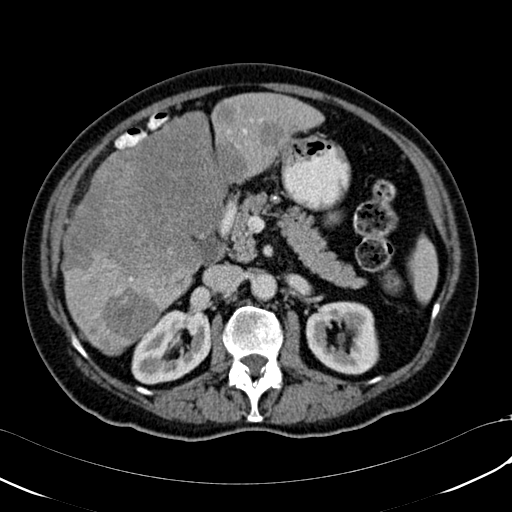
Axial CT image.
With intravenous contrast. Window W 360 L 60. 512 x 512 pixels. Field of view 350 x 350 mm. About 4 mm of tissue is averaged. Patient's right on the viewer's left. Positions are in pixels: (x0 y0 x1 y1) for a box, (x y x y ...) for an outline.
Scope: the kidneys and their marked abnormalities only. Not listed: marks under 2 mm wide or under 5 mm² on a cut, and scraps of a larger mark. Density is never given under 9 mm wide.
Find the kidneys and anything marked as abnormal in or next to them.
Right kidney tissue: outline (171 311 181 312 187 316 193 316 196 314 204 314 207 316 210 321 211 327 210 351 202 362 183 377 160 384 142 384 136 380 132 372 132 360 134 358 134 352 136 347 143 337 157 325 160 319). Left kidney tissue: outline (345 302 359 303 364 305 372 312 374 317 374 328 379 347 379 357 378 361 373 368 366 371 363 374 345 374 327 367 316 358 311 351 306 339 307 322 310 316 318 312 328 304).
No focal abnormality is marked in either kidney on this image.